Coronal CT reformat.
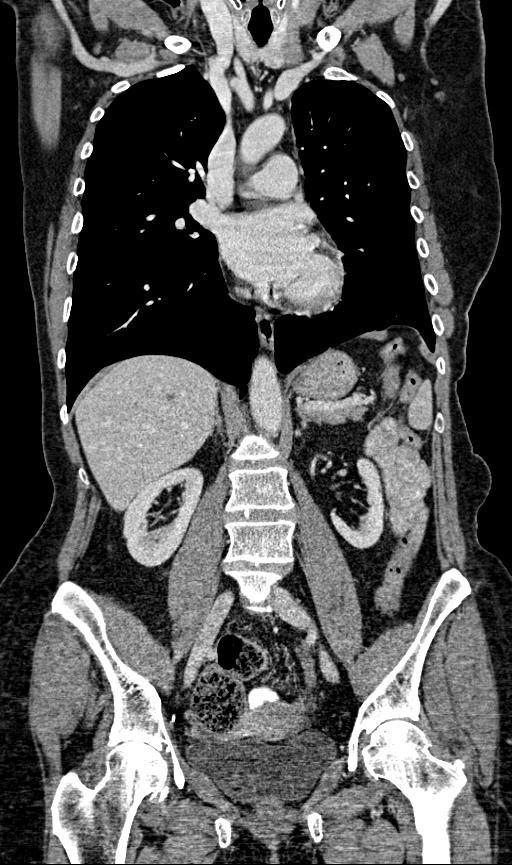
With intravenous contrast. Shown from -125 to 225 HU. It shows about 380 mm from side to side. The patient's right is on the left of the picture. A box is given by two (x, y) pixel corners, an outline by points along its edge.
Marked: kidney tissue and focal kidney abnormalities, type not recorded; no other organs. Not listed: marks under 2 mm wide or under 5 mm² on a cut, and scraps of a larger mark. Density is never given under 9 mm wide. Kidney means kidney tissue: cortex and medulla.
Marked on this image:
The right renal parenchyma is at (122, 467)-(205, 569). The left renal parenchyma is at (330, 457)-(386, 552).
No focal abnormality is marked in either kidney on this image.